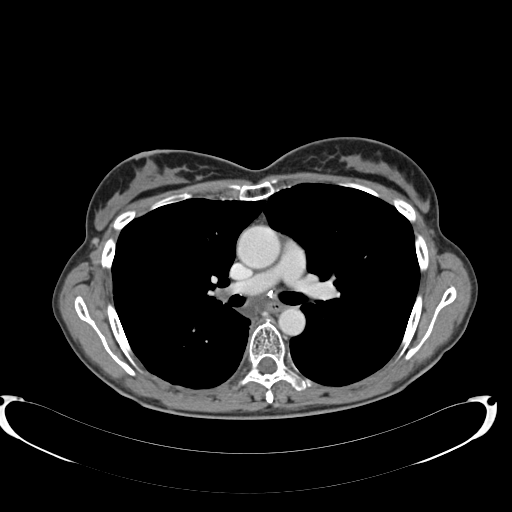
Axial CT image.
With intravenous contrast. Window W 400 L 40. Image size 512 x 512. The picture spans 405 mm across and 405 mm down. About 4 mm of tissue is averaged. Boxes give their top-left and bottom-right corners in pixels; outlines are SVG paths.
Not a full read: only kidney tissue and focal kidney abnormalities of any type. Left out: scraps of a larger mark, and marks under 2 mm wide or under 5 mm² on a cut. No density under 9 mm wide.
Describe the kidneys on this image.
This slice is about 16 cm above the level of the kidney and shows no kidney.